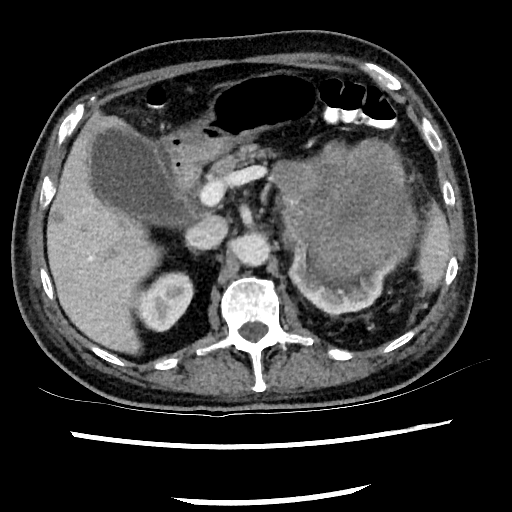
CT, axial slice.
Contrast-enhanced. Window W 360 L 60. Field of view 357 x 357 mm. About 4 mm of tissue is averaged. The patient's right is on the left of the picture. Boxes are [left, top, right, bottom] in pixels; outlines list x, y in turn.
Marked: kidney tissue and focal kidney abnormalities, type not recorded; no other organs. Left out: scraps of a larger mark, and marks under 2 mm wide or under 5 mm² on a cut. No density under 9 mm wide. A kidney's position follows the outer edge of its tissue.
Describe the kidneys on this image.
Right kidney tissue: outline [168, 274, 186, 275, 192, 283, 192, 289, 194, 290, 194, 294, 192, 295, 191, 303, 189, 304, 185, 313, 175, 322, 175, 324, 173, 324, 166, 330, 159, 331, 155, 330, 154, 328, 149, 328, 146, 326, 145, 322, 139, 316, 135, 303, 139, 295, 143, 291, 148, 290, 158, 278], cut through its upper pole. Left kidney tissue: outline [294, 247, 301, 247, 306, 249, 314, 257, 319, 266, 324, 271, 330, 275, 337, 277, 357, 277, 379, 265, 386, 265, 393, 263, 396, 264, 394, 266, 395, 268, 386, 276, 384, 281, 383, 293, 376, 303, 371, 307, 366, 309, 360, 309, 359, 309, 361, 311, 357, 312, 342, 313, 339, 316, 329, 316, 331, 315, 325, 313, 314, 305, 293, 284, 290, 278, 290, 268, 296, 256, 296, 252, 293, 249].
11.2 x 10.0 cm abnormality of the left kidney, outline [369, 140, 379, 140, 383, 142, 398, 156, 406, 181, 409, 185, 411, 195, 413, 197, 413, 209, 420, 220, 420, 234, 412, 250, 405, 258, 392, 264, 380, 265, 358, 277, 336, 277, 329, 275, 323, 271, 319, 267, 314, 258, 305, 249, 300, 247, 289, 247, 286, 244, 286, 226, 283, 218, 282, 208, 282, 190, 277, 183, 273, 171, 276, 165, 279, 163, 298, 162, 317, 157, 323, 152, 326, 147, 331, 145, 339, 145, 348, 149, 357, 147]; average density 60 HU, higher than the kidney tissue beside it (about 30 HU).
The right kidney shows no marked abnormality here.